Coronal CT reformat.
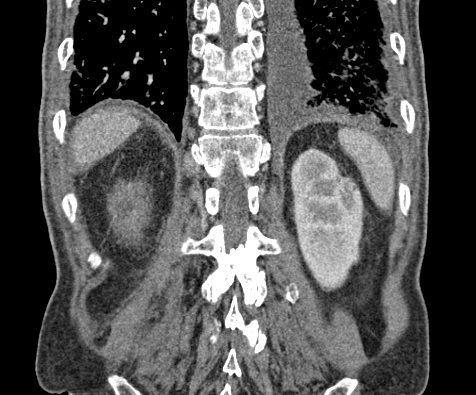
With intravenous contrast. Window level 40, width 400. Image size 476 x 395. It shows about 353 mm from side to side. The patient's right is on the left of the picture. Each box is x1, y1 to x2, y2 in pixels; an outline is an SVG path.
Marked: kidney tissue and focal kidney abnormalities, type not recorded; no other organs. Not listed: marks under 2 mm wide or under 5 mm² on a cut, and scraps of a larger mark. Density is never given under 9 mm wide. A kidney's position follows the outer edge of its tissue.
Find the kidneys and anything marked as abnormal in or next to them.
Right kidney tissue: outline M120 181H144L149 185V197H123L120 203V206L123 209L131 210L138 215L149 214L143 231L137 229L117 232L110 221L108 209L109 200L106 198V195L116 189Z. The left renal parenchyma is at x1=288 y1=148 x2=365 y2=290.
Focal abnormality of the right kidney, 19 x 6 mm, at x1=116 y1=228 x2=144 y2=238. Focal abnormality of the right kidney, medial part, 26 x 17 mm, at x1=119 y1=196 x2=156 y2=216; attenuation near 30 HU, close to the kidney tissue beside it (about 40 HU). Focal abnormality of the left kidney, at x1=352 y1=185 x2=358 y2=192; under 5 mm on this cut.